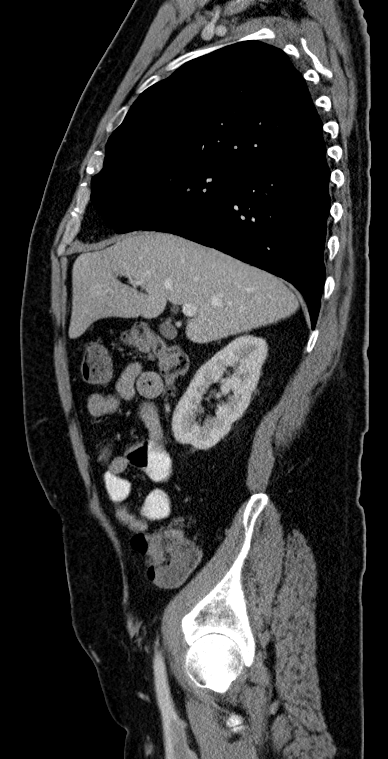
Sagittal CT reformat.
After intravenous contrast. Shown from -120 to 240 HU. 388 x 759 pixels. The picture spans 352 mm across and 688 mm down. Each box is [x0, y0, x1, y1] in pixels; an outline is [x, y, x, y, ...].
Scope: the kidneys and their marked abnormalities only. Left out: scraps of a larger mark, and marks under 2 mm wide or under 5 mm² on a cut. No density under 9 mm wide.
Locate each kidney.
Right kidney tissue: outline [242, 336, 254, 336, 261, 338, 266, 342, 268, 346, 267, 358, 260, 373, 258, 387, 252, 395, 250, 405, 242, 414, 240, 419, 231, 427, 229, 433, 219, 443, 211, 448, 198, 449, 190, 444, 178, 442, 173, 433, 171, 421, 176, 407, 193, 377, 204, 363, 227, 344].
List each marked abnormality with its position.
No focal abnormality is marked in the right kidney on this image.